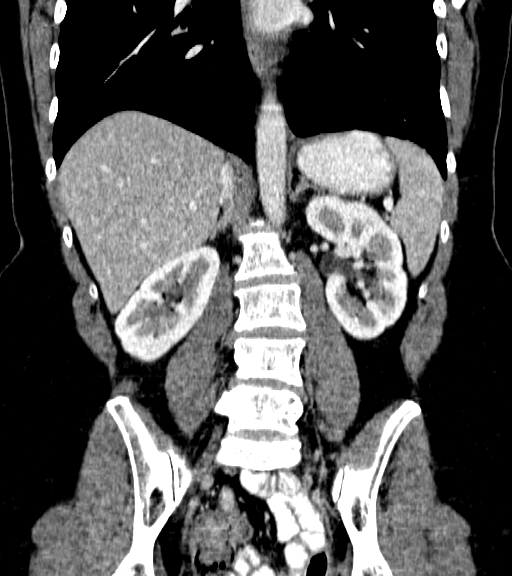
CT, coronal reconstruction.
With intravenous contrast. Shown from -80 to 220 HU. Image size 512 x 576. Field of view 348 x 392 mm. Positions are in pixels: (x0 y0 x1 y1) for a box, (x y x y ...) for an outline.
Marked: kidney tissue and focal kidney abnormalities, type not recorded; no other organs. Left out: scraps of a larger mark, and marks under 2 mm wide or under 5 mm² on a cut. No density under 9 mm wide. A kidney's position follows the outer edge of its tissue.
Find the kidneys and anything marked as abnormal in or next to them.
Right kidney tissue: outline (200 247 211 247 219 254 218 274 211 290 208 304 202 316 179 342 156 360 153 360 151 362 144 362 126 353 123 349 118 334 115 331 115 322 121 309 136 291 142 286 142 283 145 278 153 271 162 267 182 254 190 252 194 249 198 249). Left kidney tissue: outline (323 196 328 196 333 199 343 199 345 201 363 201 377 212 399 238 403 252 402 266 407 278 407 300 401 316 397 322 387 327 376 338 371 338 369 340 361 340 359 338 355 338 337 320 332 313 326 300 326 289 328 281 332 276 340 274 345 280 346 291 351 296 354 296 357 300 365 306 366 306 368 304 366 302 372 294 369 283 377 275 377 274 373 269 366 252 364 252 361 258 355 258 356 253 351 245 348 243 334 243 328 238 324 238 318 234 308 224 305 210 309 201 318 199).
No focal abnormality is marked in either kidney on this image.